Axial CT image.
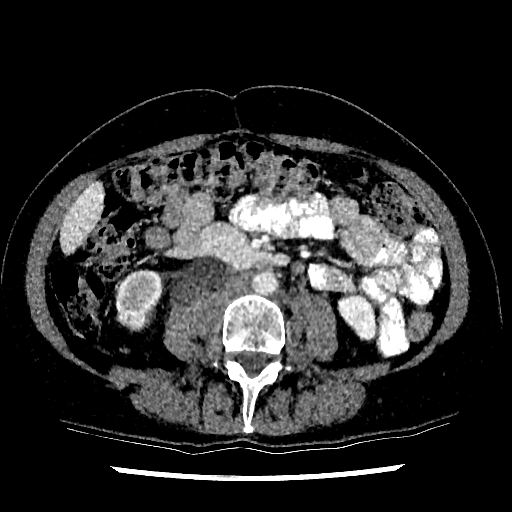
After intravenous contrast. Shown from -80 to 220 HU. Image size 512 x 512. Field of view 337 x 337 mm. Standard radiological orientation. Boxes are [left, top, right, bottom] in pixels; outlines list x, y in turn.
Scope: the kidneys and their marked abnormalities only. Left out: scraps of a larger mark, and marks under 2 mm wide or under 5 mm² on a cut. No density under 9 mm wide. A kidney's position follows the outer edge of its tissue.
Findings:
Right kidney [115, 268, 166, 333], cut through its lower pole. Left kidney [337, 293, 377, 342], cut through its lower pole.
No focal lesion is recorded in either kidney on this cut.